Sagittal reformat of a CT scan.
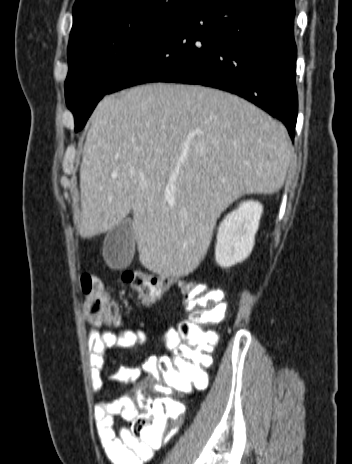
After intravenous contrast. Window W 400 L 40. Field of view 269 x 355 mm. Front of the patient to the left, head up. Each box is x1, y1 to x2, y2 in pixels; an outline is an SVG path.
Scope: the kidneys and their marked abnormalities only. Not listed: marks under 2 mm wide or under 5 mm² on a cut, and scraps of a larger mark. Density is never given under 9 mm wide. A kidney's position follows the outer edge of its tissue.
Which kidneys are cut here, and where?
Right kidney tissue: outline M247 202H254L262 206V215L259 220L258 229L256 231L253 248L249 256L245 260L229 268H221L216 262V243L219 227L221 222L228 214L235 210L241 204H245Z.
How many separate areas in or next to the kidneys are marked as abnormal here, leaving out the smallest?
None.
No focal lesion is recorded in the right kidney on this cut.